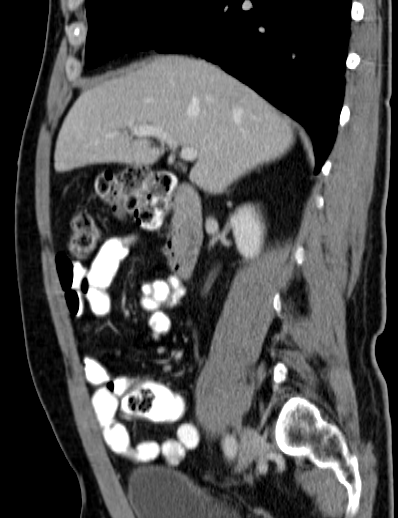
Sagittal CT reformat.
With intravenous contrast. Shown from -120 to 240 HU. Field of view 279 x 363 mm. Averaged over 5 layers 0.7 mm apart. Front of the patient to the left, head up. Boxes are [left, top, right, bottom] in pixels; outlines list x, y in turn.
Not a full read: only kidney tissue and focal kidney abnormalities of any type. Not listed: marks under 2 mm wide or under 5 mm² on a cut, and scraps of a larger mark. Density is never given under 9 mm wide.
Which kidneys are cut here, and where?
Right kidney [231, 203, 265, 260].
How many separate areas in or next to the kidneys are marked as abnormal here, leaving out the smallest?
None.
No focal lesion is recorded in the right kidney on this cut.